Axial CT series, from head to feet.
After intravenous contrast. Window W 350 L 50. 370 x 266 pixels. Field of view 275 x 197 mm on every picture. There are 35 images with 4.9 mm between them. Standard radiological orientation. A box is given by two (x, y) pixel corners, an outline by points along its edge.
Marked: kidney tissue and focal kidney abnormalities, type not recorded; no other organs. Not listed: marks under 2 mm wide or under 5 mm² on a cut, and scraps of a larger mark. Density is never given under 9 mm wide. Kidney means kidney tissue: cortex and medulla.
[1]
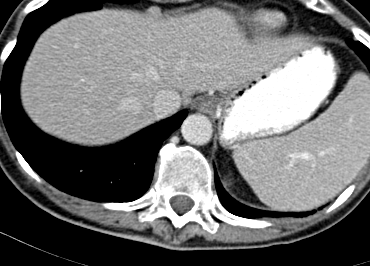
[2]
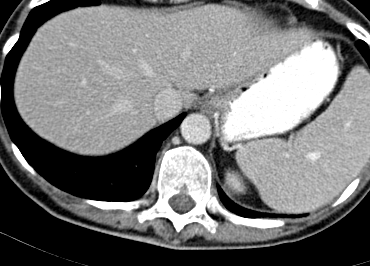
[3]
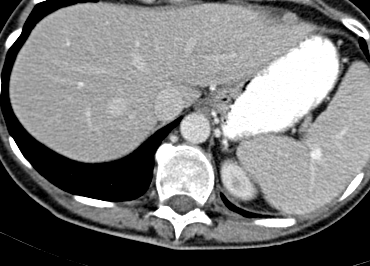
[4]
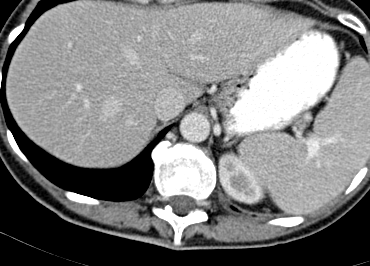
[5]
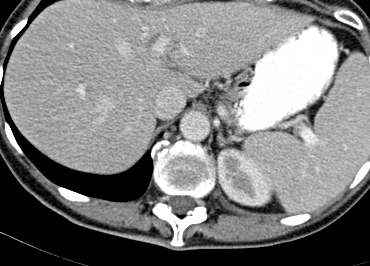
The left kidney comes into view on image 2. Image 4: left kidney (217, 151)-(266, 205). No lesion is marked on images 1 to 5.
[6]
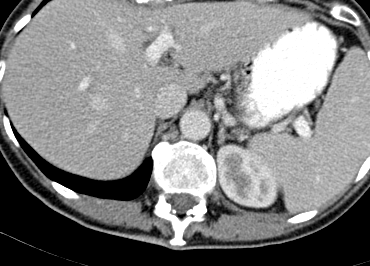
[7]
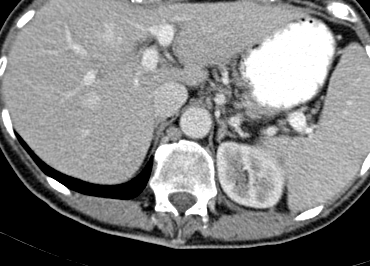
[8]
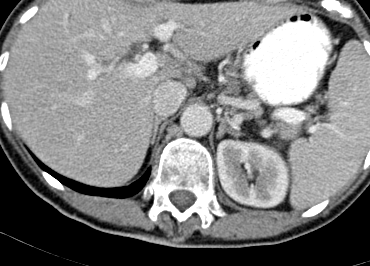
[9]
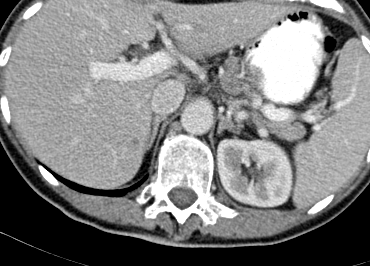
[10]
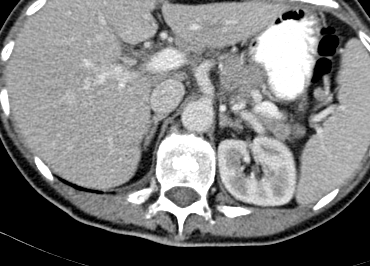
On image 10, left kidney (216, 134)-(298, 208). Images 6 to 10: no lesion recorded.
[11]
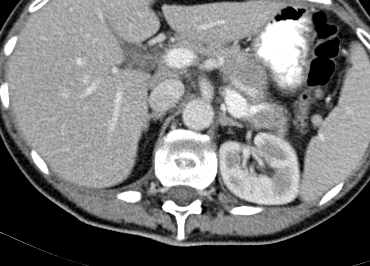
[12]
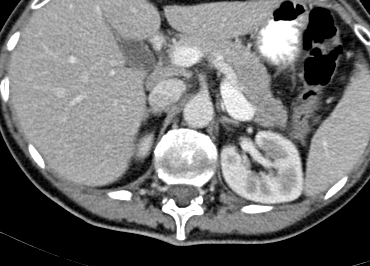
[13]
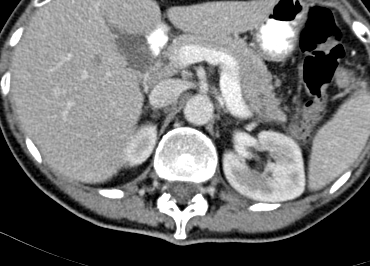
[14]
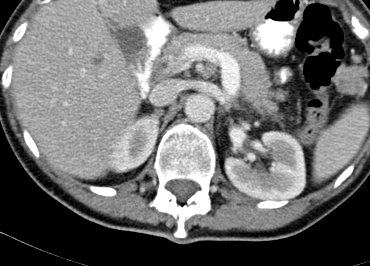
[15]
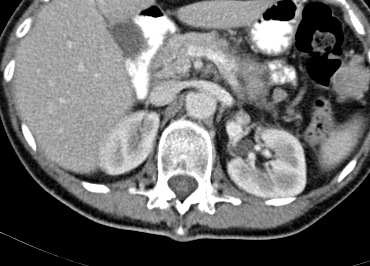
Right kidney: first seen on image 12. On image 11, left kidney (217, 130)-(302, 207). No lesion is marked on images 11 to 15.
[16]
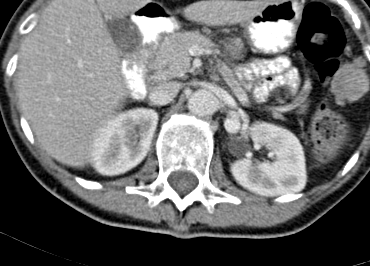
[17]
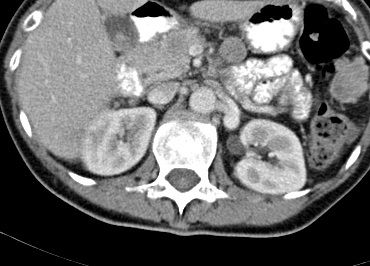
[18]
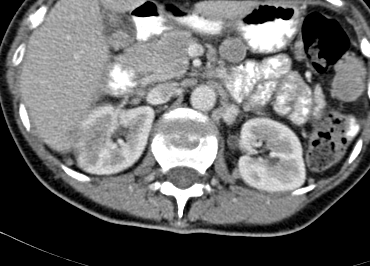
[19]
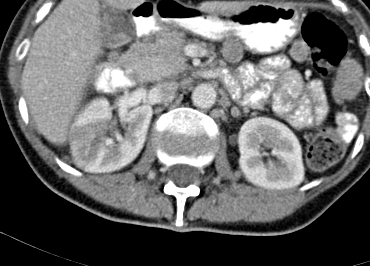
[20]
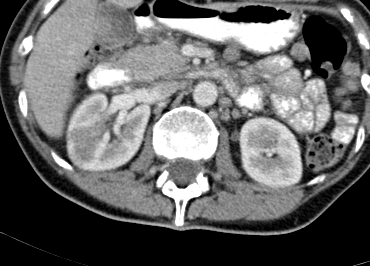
On image 18, right kidney outline (102, 104) (109, 104) (113, 106) (113, 108) (116, 110) (119, 109) (120, 121) (121, 110) (130, 110) (139, 107) (149, 107) (154, 110) (154, 120) (152, 121) (150, 133) (148, 134) (146, 145) (144, 146) (143, 152) (131, 166) (123, 171) (115, 172) (113, 174) (92, 174) (85, 172) (78, 166) (77, 159) (75, 158) (75, 144) (95, 144) (107, 142) (101, 139) (103, 135) (103, 133) (101, 130) (103, 129) (102, 129) (85, 127) (82, 133) (78, 132) (81, 127) (80, 125) (78, 127) (78, 124) (88, 115) (90, 110) and left kidney (237, 116)-(308, 193). The right kidney shows a lesion that goes on past image 20.
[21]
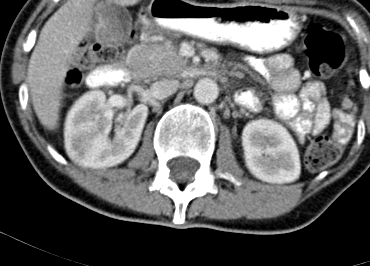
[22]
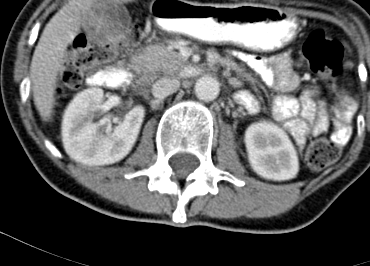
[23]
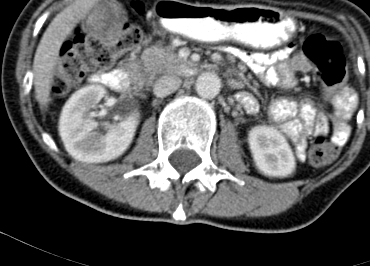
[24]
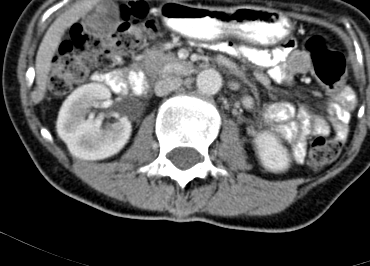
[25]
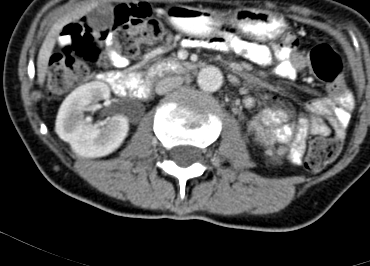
On image 22, right kidney (59, 85)-(146, 168) and left kidney (243, 119)-(301, 182). The right kidney has a lesion of 27 x 15 mm, lateral mid portion, seen from image 17 to 21; on image 19 it is at outline (79, 127) (88, 129) (93, 129) (95, 128) (96, 129) (101, 129) (97, 131) (101, 132) (103, 136) (99, 138) (101, 139) (100, 140) (101, 141) (105, 141) (99, 144) (87, 144) (86, 143) (75, 143) (73, 141) (75, 140) (72, 139) (72, 136) (70, 133) (75, 133) (76, 133) (75, 132) (69, 132) (76, 130) (77, 129) (76, 129) (73, 128) (78, 128); average density 80 HU, close to the kidney tissue beside it (about 95 HU). Left kidney: last seen on image 24.
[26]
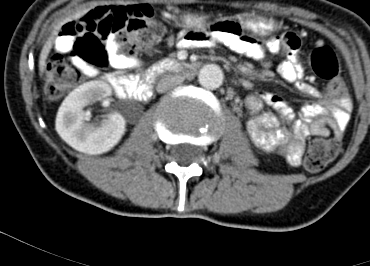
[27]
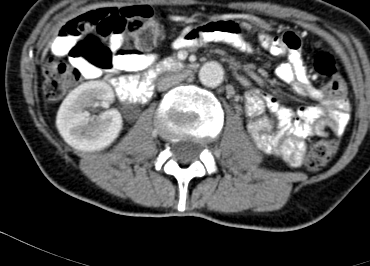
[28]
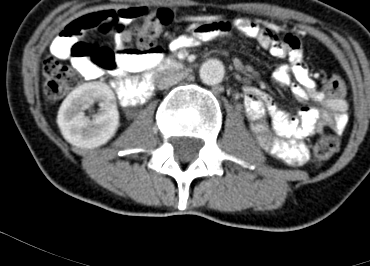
Image 26: right kidney (53, 79)-(127, 157). Images 26 to 28: no lesion recorded.
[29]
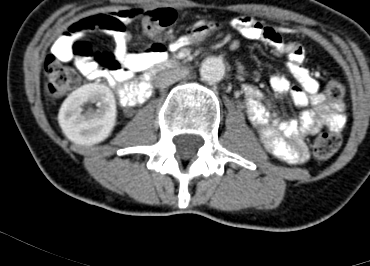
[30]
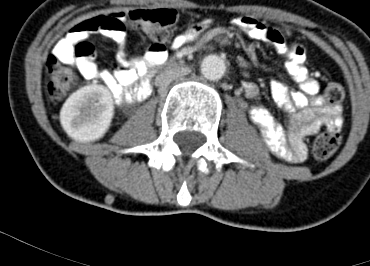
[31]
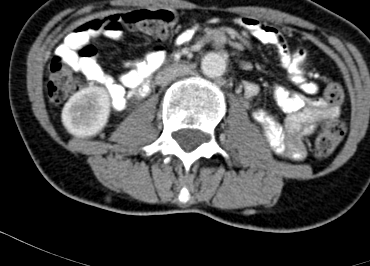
Image 29: right kidney (56, 81)-(118, 149). Images 29 to 31: no lesion recorded.
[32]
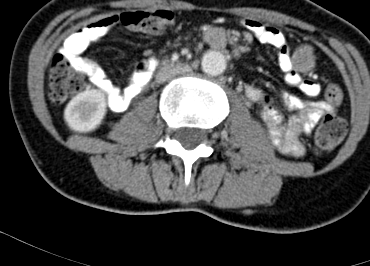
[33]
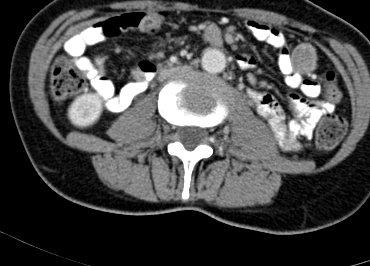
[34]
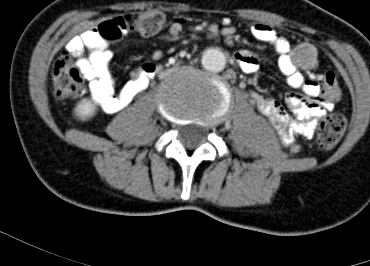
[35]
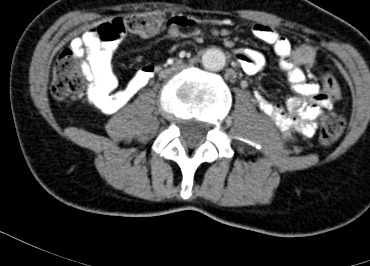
Image 33: right kidney (67, 91)-(104, 129). Images 32 to 35: no lesion recorded. The right kidney ends on image 34.
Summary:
Right kidney: about 12.5 cm long, about 170 mL of kidney tissue, one marked lesion seen on these images.
The left kidney measures about 12 cm from pole to pole (tissue volume about 180 mL), with no marked lesions.